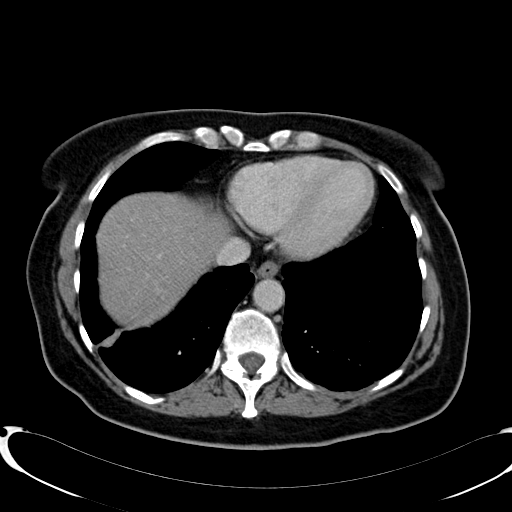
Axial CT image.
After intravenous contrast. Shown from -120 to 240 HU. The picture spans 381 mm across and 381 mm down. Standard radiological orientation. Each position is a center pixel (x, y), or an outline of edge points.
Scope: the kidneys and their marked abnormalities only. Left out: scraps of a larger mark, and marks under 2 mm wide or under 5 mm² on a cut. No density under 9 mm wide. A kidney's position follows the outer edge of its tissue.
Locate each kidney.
This slice is about 5 cm above the level of the kidneys and shows no kidney.
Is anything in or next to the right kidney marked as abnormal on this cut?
No.
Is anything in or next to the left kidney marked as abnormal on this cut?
No.